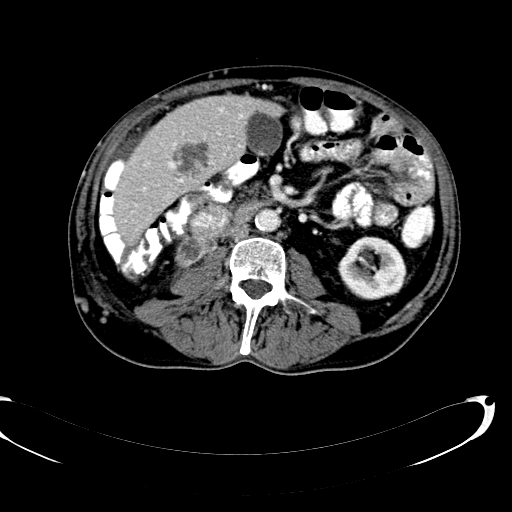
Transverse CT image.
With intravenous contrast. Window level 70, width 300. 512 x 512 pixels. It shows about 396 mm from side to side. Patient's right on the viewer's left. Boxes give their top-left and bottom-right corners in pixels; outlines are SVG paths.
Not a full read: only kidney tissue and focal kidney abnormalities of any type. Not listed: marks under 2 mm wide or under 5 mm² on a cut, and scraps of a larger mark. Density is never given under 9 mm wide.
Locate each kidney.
The right kidney is absent. Left kidney tissue: outline M365 237H374L387 240L401 253L403 263L405 264L406 269L405 281L403 282L400 291L394 293L393 295L380 297L379 299H366L365 297L359 296L351 290H349V288L341 278L339 272L340 261L347 254L350 246H352L358 239Z, cut through its lower pole.
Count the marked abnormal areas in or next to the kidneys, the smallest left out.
None.
The left kidney shows no marked lesion here.